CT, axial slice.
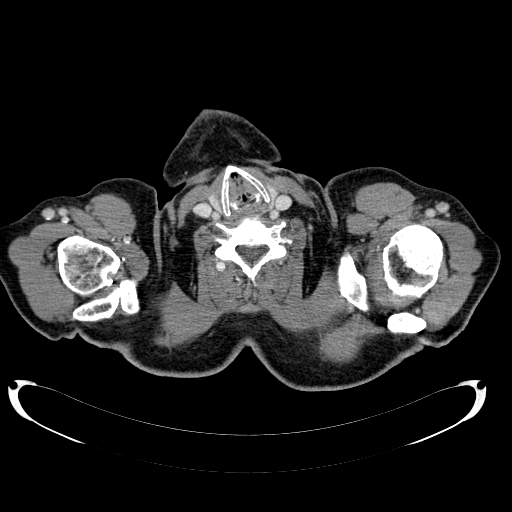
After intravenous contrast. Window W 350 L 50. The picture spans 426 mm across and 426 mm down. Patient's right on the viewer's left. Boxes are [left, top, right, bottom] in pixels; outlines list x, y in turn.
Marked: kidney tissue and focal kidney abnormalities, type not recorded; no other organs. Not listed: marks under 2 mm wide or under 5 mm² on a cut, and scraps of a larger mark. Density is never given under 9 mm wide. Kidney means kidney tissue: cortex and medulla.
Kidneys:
This slice is roughly 30 cm above the level of the kidneys and shows no kidney.